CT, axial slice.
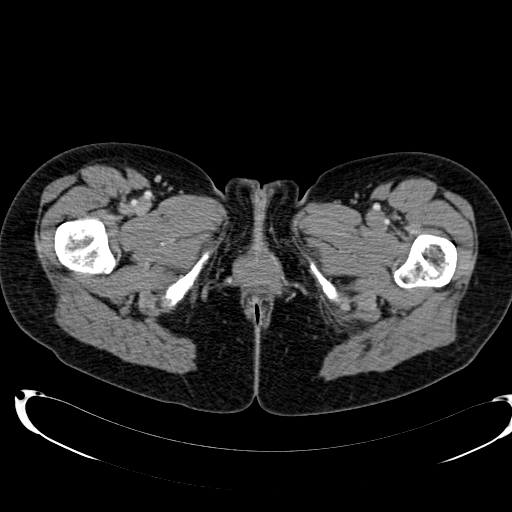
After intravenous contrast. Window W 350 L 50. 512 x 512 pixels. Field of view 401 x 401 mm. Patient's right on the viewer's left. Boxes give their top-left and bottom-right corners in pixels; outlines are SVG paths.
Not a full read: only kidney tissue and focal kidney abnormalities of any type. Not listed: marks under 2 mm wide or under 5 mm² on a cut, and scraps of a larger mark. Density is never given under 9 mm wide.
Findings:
No kidney is on this slice, which lies about 20 cm below the level of the kidneys.